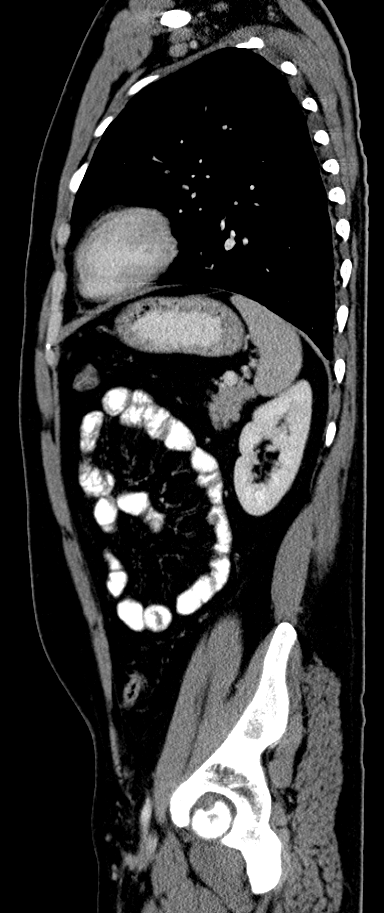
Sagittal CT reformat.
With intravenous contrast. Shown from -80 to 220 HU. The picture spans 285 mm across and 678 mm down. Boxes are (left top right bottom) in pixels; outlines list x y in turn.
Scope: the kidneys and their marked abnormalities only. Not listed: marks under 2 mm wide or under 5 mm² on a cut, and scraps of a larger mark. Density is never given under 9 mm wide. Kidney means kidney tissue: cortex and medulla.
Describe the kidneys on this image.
Left kidney tissue: outline (304 381 309 384 312 391 312 416 308 435 306 438 305 448 294 480 279 502 268 513 261 516 249 514 243 508 239 501 233 482 234 467 237 460 240 457 239 438 242 433 242 429 245 425 251 422 254 414 259 408 280 397 289 391 296 384).
No focal lesion is recorded in the left kidney on this cut.